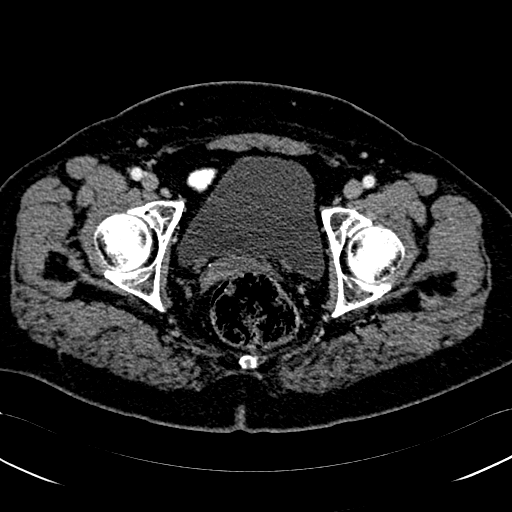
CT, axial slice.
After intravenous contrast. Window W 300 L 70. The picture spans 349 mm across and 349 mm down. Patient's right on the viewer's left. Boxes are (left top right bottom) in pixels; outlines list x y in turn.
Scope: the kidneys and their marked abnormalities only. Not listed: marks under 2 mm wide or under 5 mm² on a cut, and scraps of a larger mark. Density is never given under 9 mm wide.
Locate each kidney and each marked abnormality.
This slice is roughly 15 cm below the level of the kidneys and shows no kidney.